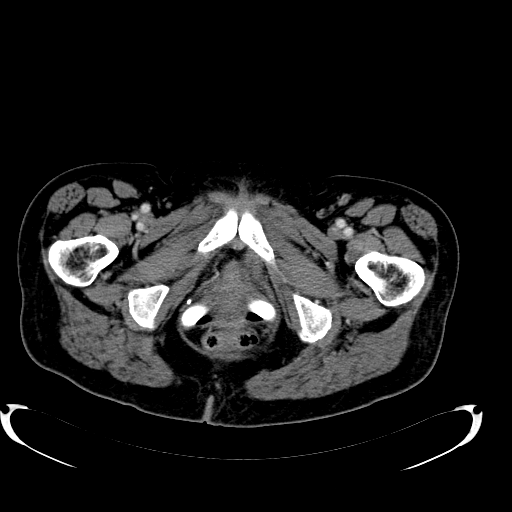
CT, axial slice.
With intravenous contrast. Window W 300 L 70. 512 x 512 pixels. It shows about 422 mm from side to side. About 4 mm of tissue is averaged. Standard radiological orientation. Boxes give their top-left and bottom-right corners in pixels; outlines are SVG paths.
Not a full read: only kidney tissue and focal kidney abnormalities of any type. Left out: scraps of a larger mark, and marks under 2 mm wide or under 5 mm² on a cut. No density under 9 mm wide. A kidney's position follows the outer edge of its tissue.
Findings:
No kidney is on this slice, which lies roughly 22 cm below the level of the kidneys.